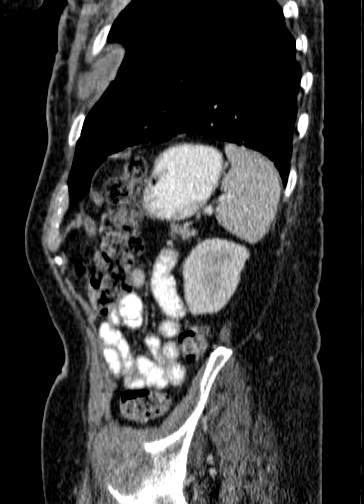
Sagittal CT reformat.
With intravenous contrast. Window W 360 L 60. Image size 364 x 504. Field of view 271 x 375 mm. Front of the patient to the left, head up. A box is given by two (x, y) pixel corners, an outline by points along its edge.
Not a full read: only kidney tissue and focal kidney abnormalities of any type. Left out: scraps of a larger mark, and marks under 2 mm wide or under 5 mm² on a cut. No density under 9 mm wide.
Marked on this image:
The left renal parenchyma is at (182, 236)-(251, 316).